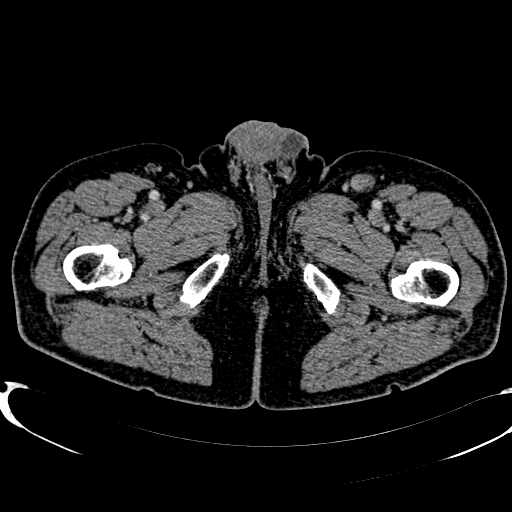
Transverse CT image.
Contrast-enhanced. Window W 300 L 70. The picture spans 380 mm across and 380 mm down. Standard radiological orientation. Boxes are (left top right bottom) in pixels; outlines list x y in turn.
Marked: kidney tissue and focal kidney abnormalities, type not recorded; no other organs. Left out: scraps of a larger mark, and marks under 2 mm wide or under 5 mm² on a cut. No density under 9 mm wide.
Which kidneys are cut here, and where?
No kidney is on this slice, which lies about 21 cm below the level of the kidney.
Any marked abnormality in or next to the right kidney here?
No.
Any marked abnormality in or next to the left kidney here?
No.